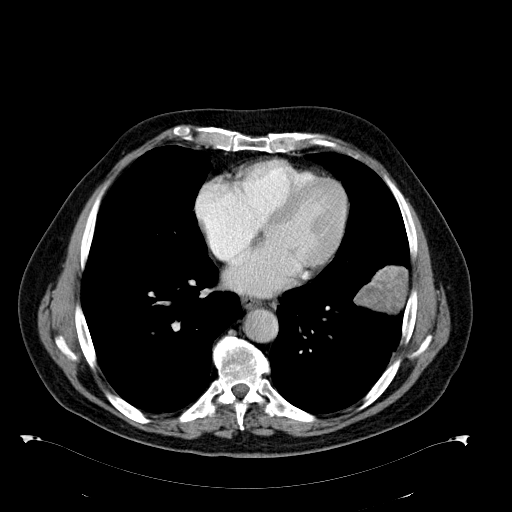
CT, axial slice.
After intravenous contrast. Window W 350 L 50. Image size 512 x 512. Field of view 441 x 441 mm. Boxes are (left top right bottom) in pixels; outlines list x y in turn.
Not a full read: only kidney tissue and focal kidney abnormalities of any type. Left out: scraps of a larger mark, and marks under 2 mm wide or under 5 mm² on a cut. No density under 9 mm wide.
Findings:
This slice is roughly 7 cm above the level of the kidneys and shows no kidney.